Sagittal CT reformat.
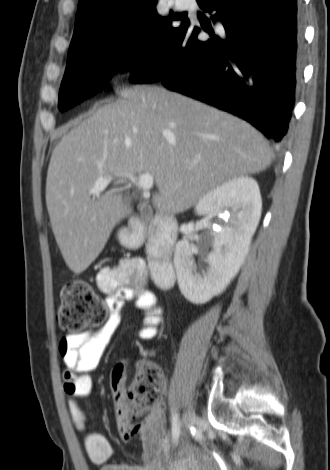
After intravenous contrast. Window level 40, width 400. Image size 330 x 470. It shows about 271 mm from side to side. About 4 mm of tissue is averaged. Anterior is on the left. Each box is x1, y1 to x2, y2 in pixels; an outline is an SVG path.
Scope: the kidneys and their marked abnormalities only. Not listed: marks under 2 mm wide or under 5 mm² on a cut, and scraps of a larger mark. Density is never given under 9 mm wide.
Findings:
Right kidney tissue: outline M241 177L255 180L258 184L261 198V215L256 225L247 254L235 277L223 292L206 303L193 304L189 300H187L181 293L178 281L175 278V247L180 241L191 243L193 246L191 255L192 265L199 272H202L207 268L209 265L208 256L214 246L216 234L229 223L230 220L237 213V212L233 209L227 208L225 212L221 215H200L197 213V204L208 192L214 188L218 187L227 181Z.
The right kidney shows no marked focal abnormality here.